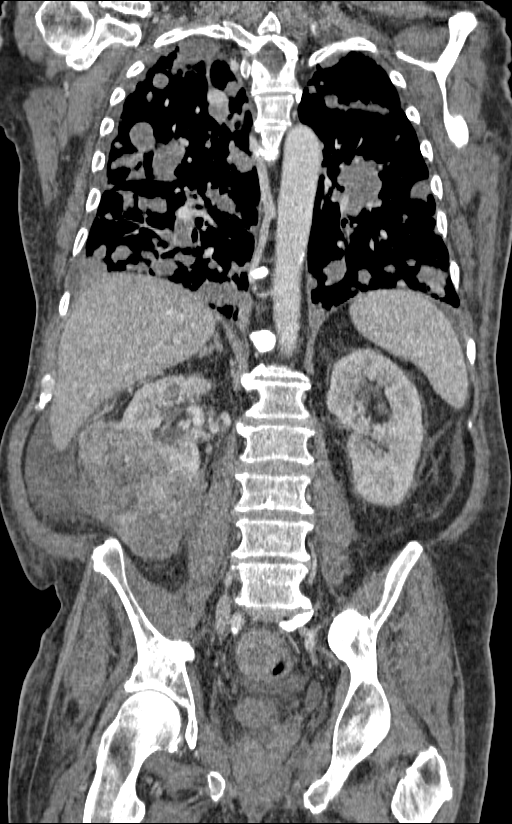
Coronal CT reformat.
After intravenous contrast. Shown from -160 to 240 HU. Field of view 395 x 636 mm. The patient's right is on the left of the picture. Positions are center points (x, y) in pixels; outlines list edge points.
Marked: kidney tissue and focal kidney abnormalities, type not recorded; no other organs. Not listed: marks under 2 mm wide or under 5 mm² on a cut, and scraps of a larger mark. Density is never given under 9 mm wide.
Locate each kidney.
Right kidney tissue: in two parts, outline (163, 375) (203, 375) (206, 379) (209, 380) (210, 389) (205, 395) (195, 395) (193, 393) (190, 393) (187, 397) (179, 397) (177, 400) (168, 403) (163, 408) (161, 423) (153, 432) (133, 430) (131, 428) (127, 428) (118, 422) (124, 415) (126, 408) (130, 405) (130, 402) (133, 399) (136, 391) (145, 383) (149, 383) (151, 381) (160, 379) and outline (181, 437) (193, 438) (198, 449) (202, 470) (199, 471) (197, 475) (188, 475) (182, 469) (175, 467) (180, 462) (179, 461) (176, 461) (167, 455) (156, 455) (158, 451) (161, 450) (159, 447) (164, 445) (165, 441) (177, 441). Left kidney tissue: outline (356, 348) (371, 348) (383, 356) (386, 356) (402, 369) (404, 374) (416, 387) (417, 393) (420, 397) (421, 422) (423, 424) (424, 432) (423, 441) (421, 443) (420, 457) (416, 464) (410, 488) (408, 489) (404, 498) (398, 504) (393, 506) (373, 504) (361, 496) (356, 490) (353, 466) (347, 453) (347, 440) (350, 434) (353, 432) (353, 424) (356, 424) (358, 423) (353, 422) (352, 420) (340, 420) (336, 418) (328, 408) (328, 391) (331, 385) (334, 364) (343, 356) (345, 356).
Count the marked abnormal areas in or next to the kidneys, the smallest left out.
Two.
- Focal lesion of the right kidney, 12.2 x 9.7 cm, outline (94, 422) (121, 422) (129, 428) (133, 428) (135, 430) (154, 432) (152, 436) (155, 438) (154, 440) (163, 441) (165, 443) (163, 447) (159, 449) (162, 451) (159, 451) (155, 454) (156, 455) (169, 455) (174, 459) (180, 461) (175, 465) (186, 471) (188, 474) (197, 474) (197, 471) (206, 471) (203, 477) (205, 485) (201, 495) (202, 509) (200, 513) (189, 518) (193, 520) (193, 524) (190, 526) (194, 530) (190, 531) (177, 541) (181, 543) (179, 547) (182, 550) (180, 550) (178, 554) (173, 554) (164, 560) (145, 560) (140, 554) (132, 554) (129, 548) (124, 544) (126, 541) (124, 538) (120, 537) (116, 531) (110, 531) (110, 525) (107, 525) (105, 523) (99, 523) (97, 521) (92, 521) (93, 519) (88, 513) (80, 513) (78, 508) (81, 506) (82, 501) (79, 494) (82, 488) (79, 481) (81, 479) (80, 471) (83, 468) (77, 464) (80, 456) (79, 450) (77, 447) (79, 442) (77, 441) (77, 438) (81, 436) (83, 432) (82, 430) (86, 424) (92, 424); mean about 50 HU, darker than the nearby kidney tissue (about 105 HU).
- Focal lesion of the right kidney, 0.9 x 0.7 cm, at center (174, 389).
No focal abnormality is marked in the left kidney on this image.